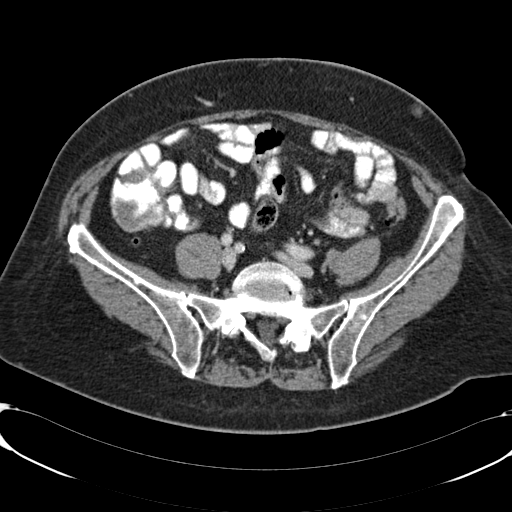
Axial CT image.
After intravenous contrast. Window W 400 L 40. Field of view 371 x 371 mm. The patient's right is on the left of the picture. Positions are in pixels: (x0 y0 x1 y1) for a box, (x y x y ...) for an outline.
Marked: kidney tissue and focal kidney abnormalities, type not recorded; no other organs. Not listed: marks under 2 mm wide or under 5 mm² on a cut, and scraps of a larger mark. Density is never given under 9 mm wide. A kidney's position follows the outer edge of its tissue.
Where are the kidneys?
The slice lies below the level of the kidneys, by about 5 cm; no kidney tissue is cut.
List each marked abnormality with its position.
None.